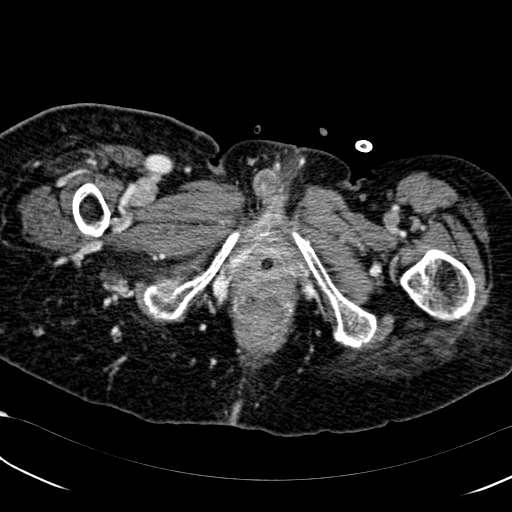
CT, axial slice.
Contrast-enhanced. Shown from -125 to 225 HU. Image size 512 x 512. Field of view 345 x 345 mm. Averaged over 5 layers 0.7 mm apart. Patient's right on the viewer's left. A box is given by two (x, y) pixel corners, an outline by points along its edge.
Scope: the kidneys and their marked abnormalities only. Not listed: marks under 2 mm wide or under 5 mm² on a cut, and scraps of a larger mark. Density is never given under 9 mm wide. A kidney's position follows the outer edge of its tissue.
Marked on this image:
This slice is about 23 cm below the level of the kidney and shows no kidney.